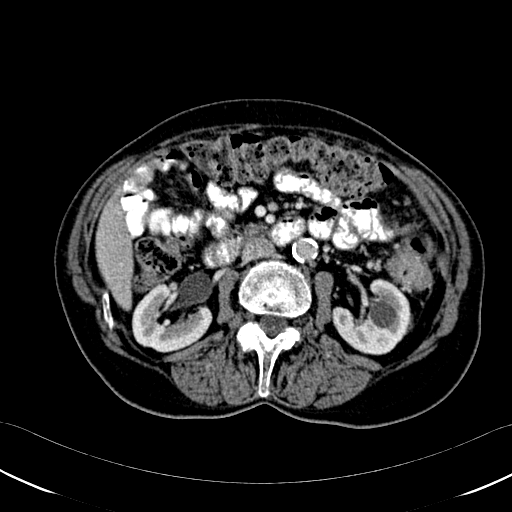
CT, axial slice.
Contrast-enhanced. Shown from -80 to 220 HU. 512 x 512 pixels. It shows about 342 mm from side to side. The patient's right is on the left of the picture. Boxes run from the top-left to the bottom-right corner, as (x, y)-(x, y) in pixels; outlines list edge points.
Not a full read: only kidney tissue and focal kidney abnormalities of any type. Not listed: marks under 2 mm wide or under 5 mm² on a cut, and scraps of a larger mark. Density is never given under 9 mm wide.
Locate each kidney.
Right kidney tissue: (130, 282)-(213, 354); the slice crosses its interpolar region. Left kidney tissue: outline (374, 280) (385, 280) (389, 283) (394, 284) (406, 296) (407, 300) (409, 301) (410, 307) (410, 325) (407, 329) (406, 334) (395, 345) (394, 349) (382, 355) (365, 354) (353, 349) (338, 334) (337, 329) (335, 328) (334, 323) (332, 322) (332, 311) (334, 310) (334, 308) (343, 307) (352, 313) (353, 318) (357, 322) (363, 322) (370, 316) (372, 321) (379, 327) (385, 328) (390, 326) (393, 323) (396, 316) (393, 308) (386, 302) (379, 302) (371, 306) (371, 302) (373, 301) (374, 297) (373, 291) (371, 290) (371, 284); the slice crosses its interpolar region.
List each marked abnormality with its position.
Abnormality of the left kidney, 18 x 17 mm, at (369, 301)-(397, 329); average density 20 HU, near water density.
No focal abnormality is marked in the right kidney on this image.